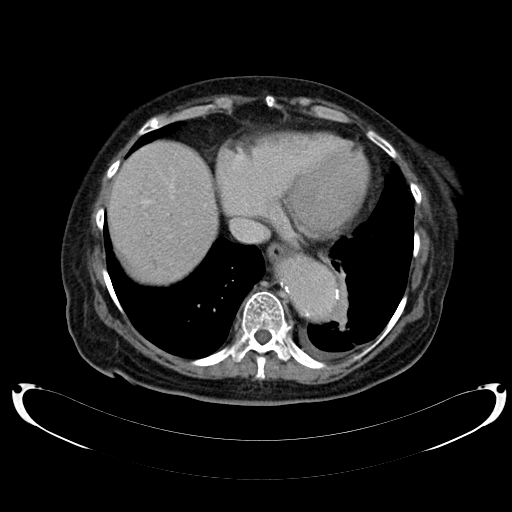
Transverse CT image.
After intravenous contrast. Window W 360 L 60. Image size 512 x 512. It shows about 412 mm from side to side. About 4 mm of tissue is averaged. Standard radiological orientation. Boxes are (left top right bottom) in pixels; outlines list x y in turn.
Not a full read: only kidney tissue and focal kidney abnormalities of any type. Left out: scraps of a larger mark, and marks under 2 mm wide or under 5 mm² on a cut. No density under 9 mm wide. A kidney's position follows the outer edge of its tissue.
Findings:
The slice lies above the level of the kidneys, by roughly 6 cm; no kidney tissue is cut.